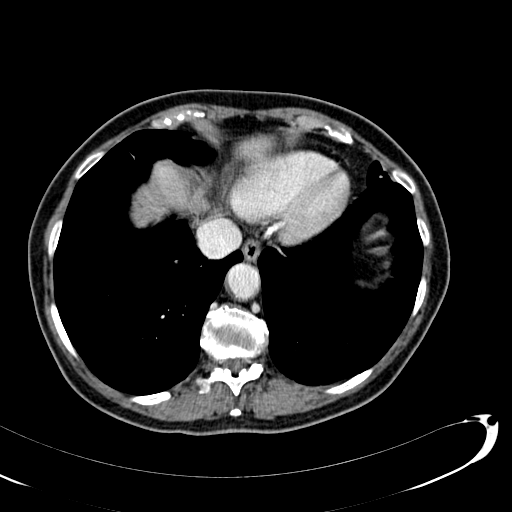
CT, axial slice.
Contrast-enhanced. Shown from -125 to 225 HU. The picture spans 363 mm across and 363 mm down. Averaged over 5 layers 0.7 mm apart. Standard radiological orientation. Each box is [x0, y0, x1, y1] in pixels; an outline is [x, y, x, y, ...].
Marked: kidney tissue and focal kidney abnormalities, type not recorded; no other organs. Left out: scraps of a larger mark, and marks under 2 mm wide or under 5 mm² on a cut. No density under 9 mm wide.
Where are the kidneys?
This slice is roughly 5 cm above the level of the kidneys and shows no kidney.
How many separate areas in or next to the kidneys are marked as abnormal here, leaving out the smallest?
None.